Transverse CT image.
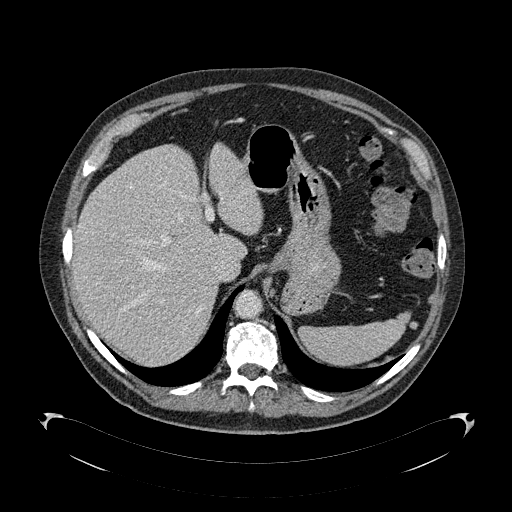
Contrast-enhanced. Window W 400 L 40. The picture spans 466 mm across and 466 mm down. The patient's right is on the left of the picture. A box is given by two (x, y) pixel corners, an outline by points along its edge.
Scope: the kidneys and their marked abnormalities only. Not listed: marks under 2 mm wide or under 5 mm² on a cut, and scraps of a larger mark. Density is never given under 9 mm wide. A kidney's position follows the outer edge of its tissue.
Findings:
The slice lies above the level of the kidneys, by roughly 6 cm; no kidney tissue is cut.